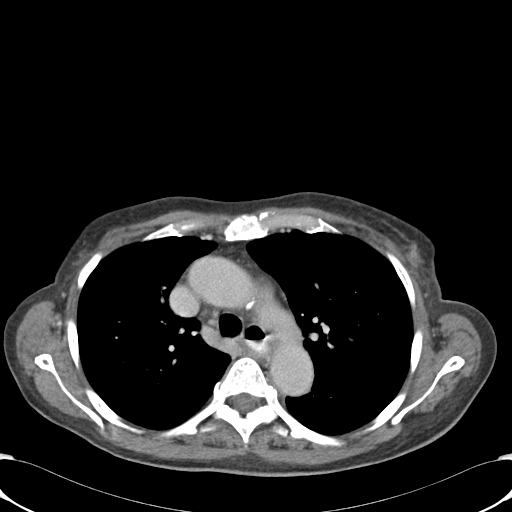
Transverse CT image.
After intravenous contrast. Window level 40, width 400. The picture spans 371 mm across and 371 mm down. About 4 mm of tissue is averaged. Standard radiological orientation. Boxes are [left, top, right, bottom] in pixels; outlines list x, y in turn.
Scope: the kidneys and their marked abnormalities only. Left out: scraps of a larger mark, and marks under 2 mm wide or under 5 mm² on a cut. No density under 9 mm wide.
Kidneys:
This slice is roughly 21 cm above the level of the kidneys and shows no kidney.